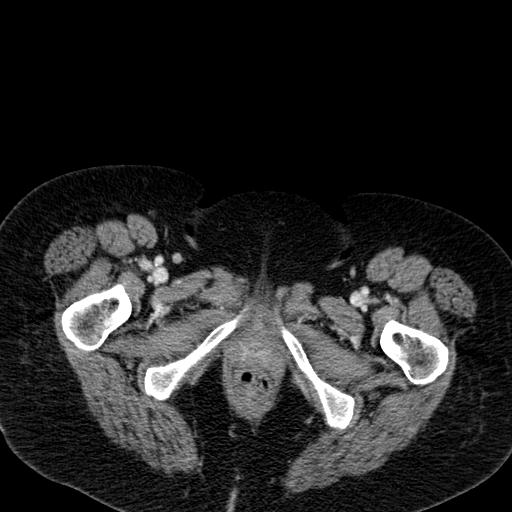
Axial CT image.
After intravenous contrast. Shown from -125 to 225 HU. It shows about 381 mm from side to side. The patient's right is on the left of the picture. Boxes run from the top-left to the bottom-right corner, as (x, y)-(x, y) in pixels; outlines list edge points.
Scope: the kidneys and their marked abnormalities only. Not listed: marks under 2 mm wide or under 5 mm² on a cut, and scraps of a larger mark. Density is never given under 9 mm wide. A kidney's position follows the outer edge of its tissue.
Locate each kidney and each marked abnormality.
This slice is about 19 cm below the level of the kidneys and shows no kidney.